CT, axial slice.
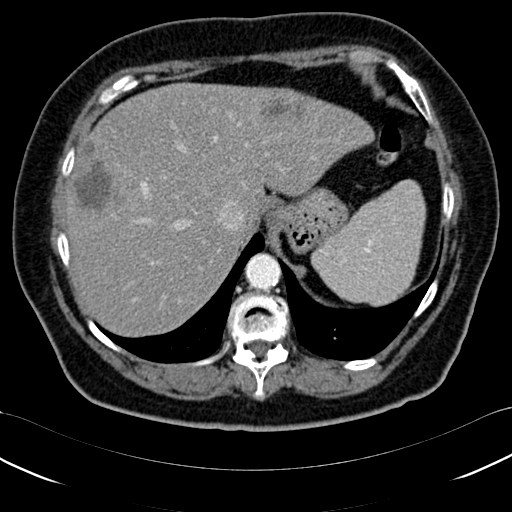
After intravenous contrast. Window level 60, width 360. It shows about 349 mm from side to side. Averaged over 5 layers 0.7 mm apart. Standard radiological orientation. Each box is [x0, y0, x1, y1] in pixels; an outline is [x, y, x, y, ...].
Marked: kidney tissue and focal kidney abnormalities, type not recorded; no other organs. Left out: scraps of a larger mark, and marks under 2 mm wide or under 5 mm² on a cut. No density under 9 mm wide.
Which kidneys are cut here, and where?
The slice lies above the level of the kidneys, by less than 3 cm; no kidney tissue is cut.
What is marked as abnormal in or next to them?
None.